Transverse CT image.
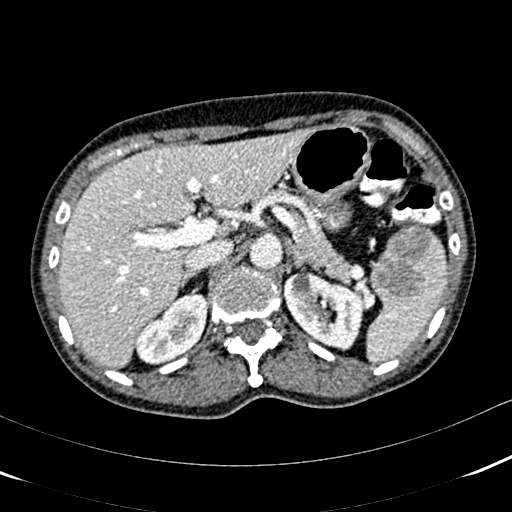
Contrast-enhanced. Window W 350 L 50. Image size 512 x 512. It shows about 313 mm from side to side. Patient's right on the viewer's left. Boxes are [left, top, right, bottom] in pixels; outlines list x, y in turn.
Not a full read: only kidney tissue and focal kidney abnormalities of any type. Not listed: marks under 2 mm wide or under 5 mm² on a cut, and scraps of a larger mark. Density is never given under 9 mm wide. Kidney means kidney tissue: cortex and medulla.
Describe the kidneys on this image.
Right kidney tissue: outline [188, 295, 195, 295, 201, 299, 205, 297, 207, 302, 207, 320, 199, 340, 187, 352, 181, 356, 176, 356, 175, 359, 166, 361, 159, 365, 152, 365, 144, 362, 139, 356, 137, 349, 138, 340, 143, 330, 156, 319, 162, 316, 180, 298], cut through its upper pole. Left kidney tissue: outline [291, 275, 295, 276, 292, 281, 291, 288, 296, 294, 299, 295, 304, 295, 310, 292, 311, 283, 309, 275, 316, 275, 322, 278, 323, 280, 326, 280, 331, 285, 347, 286, 354, 293, 360, 294, 362, 296, 362, 326, 358, 331, 357, 339, 347, 350, 332, 347, 331, 345, 324, 344, 320, 340, 317, 340, 307, 329, 304, 329, 294, 319, 293, 313, 288, 308, 284, 296, 284, 287, 286, 280], at the level of its upper pole.
- Focal lesion of the left kidney, anteromedial part, 15 x 13 mm, at [290, 271, 312, 296]; about 25 HU inside, hypodense to the adjacent parenchyma (160 HU).
No focal abnormality is marked in the right kidney on this image.